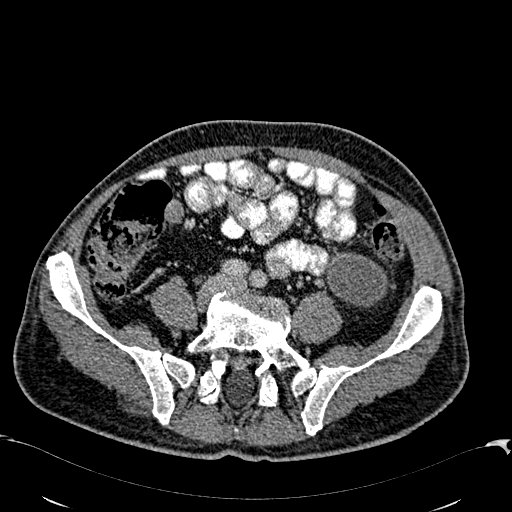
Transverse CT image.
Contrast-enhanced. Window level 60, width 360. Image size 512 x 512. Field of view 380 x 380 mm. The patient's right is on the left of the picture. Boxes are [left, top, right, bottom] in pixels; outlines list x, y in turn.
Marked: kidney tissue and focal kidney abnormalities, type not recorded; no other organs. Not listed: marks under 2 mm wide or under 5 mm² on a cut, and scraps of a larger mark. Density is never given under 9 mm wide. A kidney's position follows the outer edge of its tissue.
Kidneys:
The right kidney is not seen on this cut. On the left, this cut meets only the lesion; it joins the kidney tissue on other slices.
47 x 35 mm lesion of the left kidney, outline [347, 252, 357, 253, 366, 257, 383, 271, 387, 280, 387, 290, 384, 296, 372, 303, 352, 303, 337, 296, 332, 291, 329, 285, 330, 262, 333, 258, 342, 253]; mean about 25 HU.